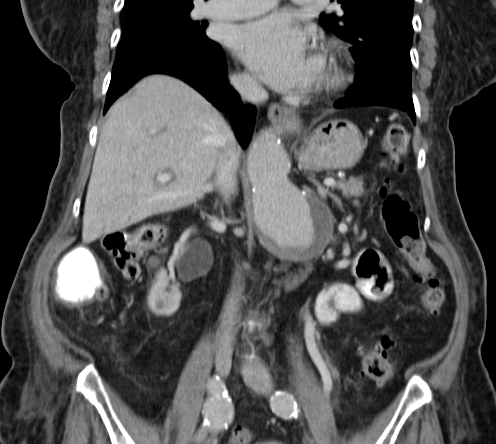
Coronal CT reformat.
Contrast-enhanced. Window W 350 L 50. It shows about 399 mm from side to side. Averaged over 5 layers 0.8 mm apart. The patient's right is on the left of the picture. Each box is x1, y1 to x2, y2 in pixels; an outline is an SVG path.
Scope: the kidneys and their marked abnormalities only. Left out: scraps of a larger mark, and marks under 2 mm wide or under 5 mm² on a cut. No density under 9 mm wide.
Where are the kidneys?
Right kidney x1=146 y1=268 x2=183 y2=318. No left kidney on this image.
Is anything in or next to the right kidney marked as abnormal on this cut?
Yes. 15 x 13 mm abnormality of the right kidney, at x1=145 y1=254 x2=163 y2=271; mean about 30 HU, darker than the nearby kidney tissue (about 105 HU). 8 x 6 mm abnormality of the right kidney, lower pole, at x1=154 y1=301 x2=166 y2=310.
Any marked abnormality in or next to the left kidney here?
No.